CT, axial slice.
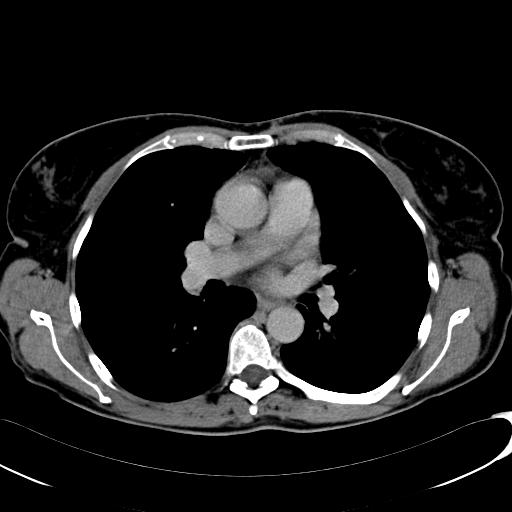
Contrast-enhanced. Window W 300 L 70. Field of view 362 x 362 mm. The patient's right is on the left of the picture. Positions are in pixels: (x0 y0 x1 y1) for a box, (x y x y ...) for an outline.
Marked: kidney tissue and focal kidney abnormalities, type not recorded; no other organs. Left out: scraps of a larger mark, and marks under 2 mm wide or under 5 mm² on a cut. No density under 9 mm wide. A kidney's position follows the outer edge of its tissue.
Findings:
No kidney is on this slice, which lies roughly 11 cm above the level of the kidneys.